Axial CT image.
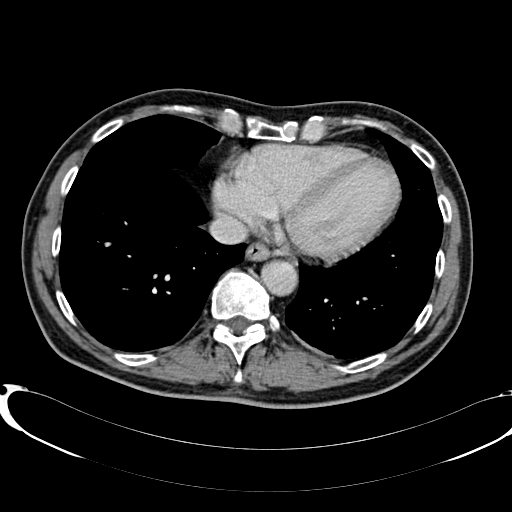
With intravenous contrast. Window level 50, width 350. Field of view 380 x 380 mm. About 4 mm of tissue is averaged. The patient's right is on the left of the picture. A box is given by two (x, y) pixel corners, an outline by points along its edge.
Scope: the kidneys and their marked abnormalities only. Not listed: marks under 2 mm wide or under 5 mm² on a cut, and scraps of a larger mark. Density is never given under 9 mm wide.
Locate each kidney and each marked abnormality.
This slice is about 11 cm above the level of the kidney and shows no kidney.